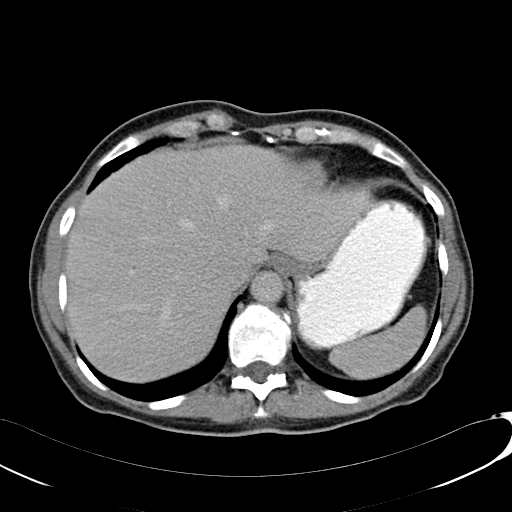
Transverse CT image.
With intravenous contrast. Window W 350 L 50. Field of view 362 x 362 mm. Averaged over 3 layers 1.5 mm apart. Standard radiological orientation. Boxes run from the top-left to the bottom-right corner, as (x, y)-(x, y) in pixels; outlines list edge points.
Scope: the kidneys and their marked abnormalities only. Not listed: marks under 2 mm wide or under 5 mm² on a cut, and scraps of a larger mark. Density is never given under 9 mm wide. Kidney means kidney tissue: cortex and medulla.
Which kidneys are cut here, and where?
This slice is less than 3 cm above the level of the kidneys and shows no kidney.
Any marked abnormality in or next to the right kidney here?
No.
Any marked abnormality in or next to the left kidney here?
No.